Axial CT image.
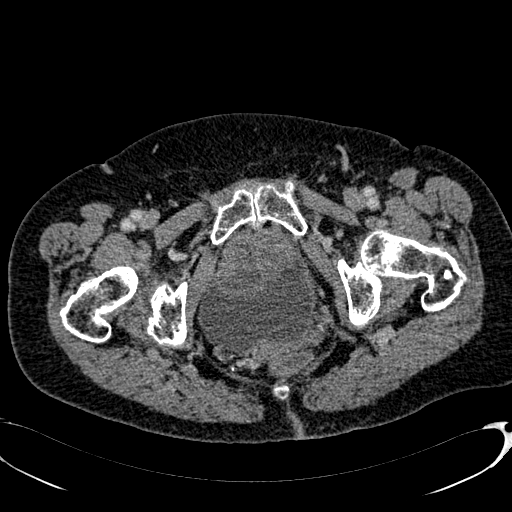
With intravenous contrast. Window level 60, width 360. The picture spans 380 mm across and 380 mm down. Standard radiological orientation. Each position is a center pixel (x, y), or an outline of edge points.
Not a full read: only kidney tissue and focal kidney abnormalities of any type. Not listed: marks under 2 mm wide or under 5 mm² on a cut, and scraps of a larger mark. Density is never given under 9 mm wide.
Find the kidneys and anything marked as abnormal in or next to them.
The slice lies below the level of the kidneys, by roughly 14 cm; no kidney tissue is cut.